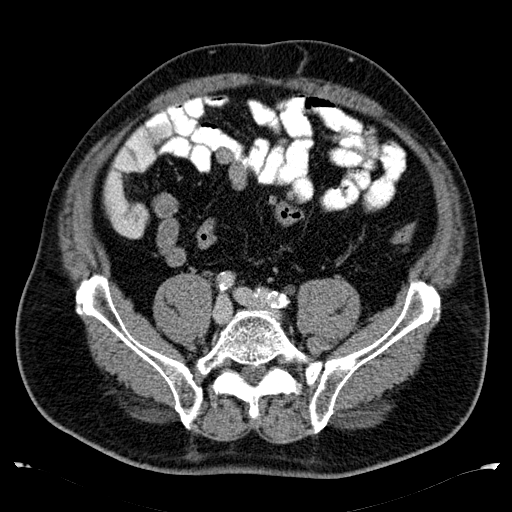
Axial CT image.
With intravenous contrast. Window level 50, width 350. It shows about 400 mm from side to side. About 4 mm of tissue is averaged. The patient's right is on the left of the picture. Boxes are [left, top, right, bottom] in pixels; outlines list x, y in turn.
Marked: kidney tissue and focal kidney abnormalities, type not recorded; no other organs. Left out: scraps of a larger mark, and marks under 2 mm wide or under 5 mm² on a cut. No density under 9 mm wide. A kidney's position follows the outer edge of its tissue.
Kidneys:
This slice is about 6 cm below the level of the kidneys and shows no kidney.